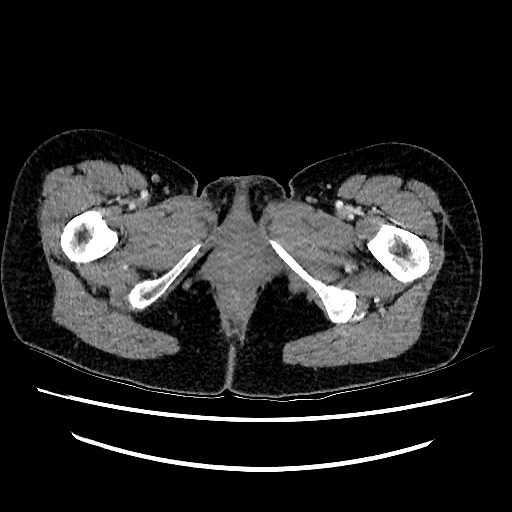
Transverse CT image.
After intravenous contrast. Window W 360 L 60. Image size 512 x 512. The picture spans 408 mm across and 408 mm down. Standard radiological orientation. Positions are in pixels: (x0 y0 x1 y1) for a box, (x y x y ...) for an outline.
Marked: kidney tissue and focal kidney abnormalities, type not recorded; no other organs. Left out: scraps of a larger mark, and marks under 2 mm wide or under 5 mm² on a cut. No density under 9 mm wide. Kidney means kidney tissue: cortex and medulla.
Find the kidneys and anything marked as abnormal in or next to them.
The slice lies below the level of the kidneys, by about 24 cm; no kidney tissue is cut.